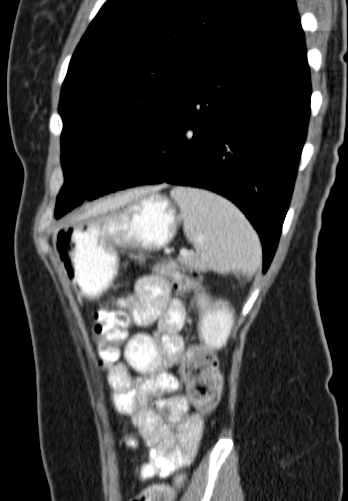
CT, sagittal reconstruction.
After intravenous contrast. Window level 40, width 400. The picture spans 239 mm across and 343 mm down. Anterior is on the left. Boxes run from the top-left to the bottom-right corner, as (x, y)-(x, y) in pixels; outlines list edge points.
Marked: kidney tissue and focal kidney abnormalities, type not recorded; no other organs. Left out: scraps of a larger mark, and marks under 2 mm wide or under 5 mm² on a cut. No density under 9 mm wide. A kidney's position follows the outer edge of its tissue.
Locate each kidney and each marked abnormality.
The left renal parenchyma is at (197, 300)-(236, 351).
The left kidney shows no marked abnormality here.